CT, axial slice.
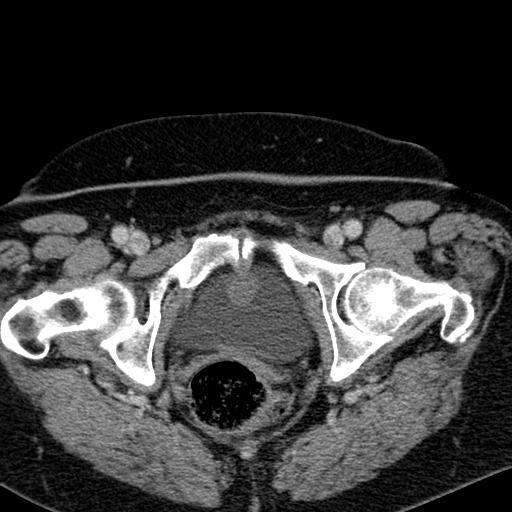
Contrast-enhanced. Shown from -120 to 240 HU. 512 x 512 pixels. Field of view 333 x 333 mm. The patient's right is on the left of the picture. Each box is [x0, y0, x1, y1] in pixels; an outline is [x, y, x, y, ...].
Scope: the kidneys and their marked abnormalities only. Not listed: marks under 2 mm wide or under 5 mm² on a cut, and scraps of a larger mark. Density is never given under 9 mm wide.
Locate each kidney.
The slice lies below the level of the kidneys, by about 17 cm; no kidney tissue is cut.
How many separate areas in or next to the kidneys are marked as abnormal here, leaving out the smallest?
None.